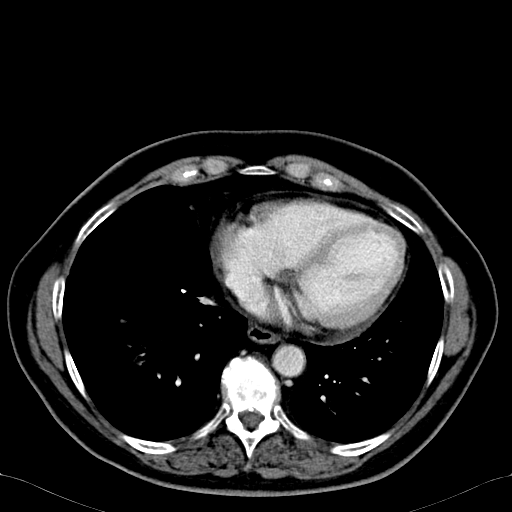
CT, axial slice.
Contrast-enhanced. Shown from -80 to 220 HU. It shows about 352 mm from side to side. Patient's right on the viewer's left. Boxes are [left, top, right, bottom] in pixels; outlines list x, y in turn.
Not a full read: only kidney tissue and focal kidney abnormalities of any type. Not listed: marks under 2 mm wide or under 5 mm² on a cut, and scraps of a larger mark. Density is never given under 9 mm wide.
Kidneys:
This slice is about 9 cm above the level of the kidney and shows no kidney.